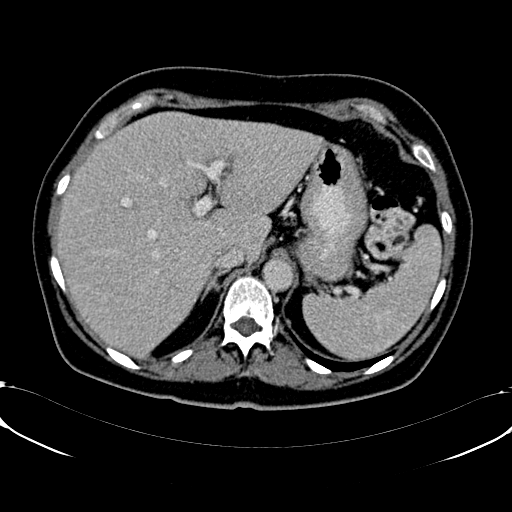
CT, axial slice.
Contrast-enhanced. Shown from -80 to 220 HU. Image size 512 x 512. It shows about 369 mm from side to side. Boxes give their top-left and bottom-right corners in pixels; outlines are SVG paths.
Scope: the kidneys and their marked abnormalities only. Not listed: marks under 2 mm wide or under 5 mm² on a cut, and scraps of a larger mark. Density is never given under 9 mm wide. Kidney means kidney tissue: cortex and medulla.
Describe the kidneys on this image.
This slice is less than 3 cm above the level of the kidneys and shows no kidney.